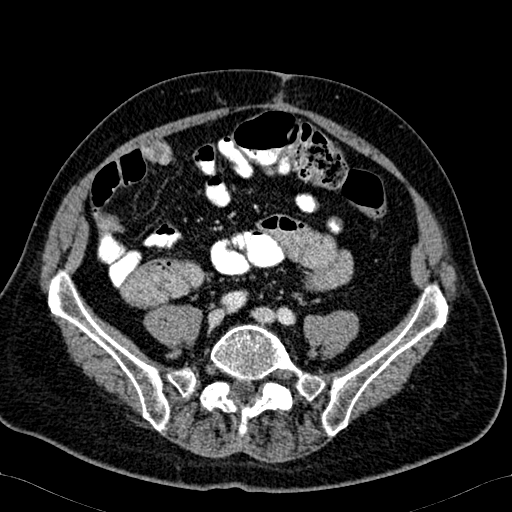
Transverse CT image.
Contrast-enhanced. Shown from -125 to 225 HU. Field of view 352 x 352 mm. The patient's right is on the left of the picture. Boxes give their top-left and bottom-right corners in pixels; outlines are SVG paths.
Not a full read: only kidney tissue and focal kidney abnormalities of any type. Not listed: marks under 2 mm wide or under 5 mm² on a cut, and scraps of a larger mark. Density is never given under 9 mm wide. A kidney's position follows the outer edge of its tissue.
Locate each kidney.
The slice lies below the level of the kidney, by about 4 cm; no kidney tissue is cut.
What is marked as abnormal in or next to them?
None.